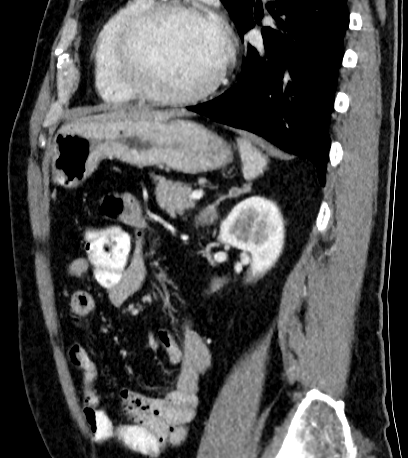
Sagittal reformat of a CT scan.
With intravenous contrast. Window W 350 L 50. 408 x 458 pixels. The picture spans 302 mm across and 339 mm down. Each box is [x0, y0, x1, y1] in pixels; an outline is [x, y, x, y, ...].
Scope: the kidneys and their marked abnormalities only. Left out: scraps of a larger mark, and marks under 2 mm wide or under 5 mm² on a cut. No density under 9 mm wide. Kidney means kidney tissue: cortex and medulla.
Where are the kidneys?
Left kidney [217, 194, 286, 278].
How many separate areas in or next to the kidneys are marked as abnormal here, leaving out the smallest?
None.
No focal abnormality is marked in the left kidney on this image.